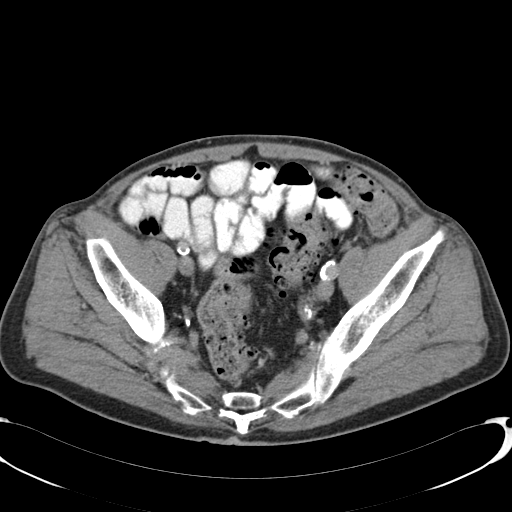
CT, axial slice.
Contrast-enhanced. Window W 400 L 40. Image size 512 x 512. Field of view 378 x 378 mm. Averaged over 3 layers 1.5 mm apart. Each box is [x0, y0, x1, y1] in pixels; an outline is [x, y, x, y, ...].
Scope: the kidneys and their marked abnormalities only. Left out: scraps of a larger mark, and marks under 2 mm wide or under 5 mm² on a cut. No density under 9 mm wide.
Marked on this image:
This slice is about 8 cm below the level of the kidneys and shows no kidney.